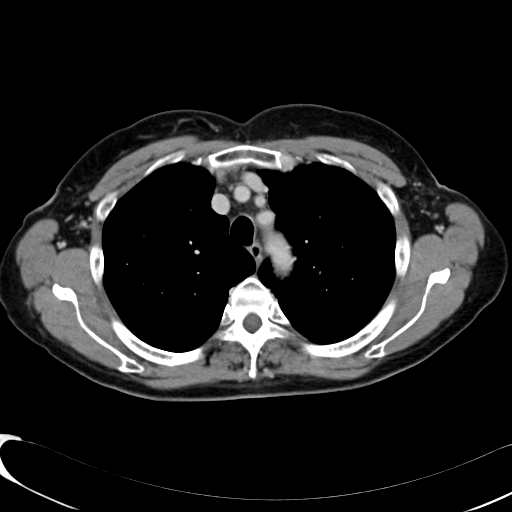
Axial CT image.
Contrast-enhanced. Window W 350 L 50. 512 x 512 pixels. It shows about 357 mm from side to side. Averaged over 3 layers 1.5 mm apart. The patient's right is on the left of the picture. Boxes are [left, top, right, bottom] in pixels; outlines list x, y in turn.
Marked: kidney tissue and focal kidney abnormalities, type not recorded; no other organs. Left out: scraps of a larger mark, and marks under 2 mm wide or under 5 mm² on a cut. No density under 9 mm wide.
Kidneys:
This slice is roughly 21 cm above the level of the kidneys and shows no kidney.